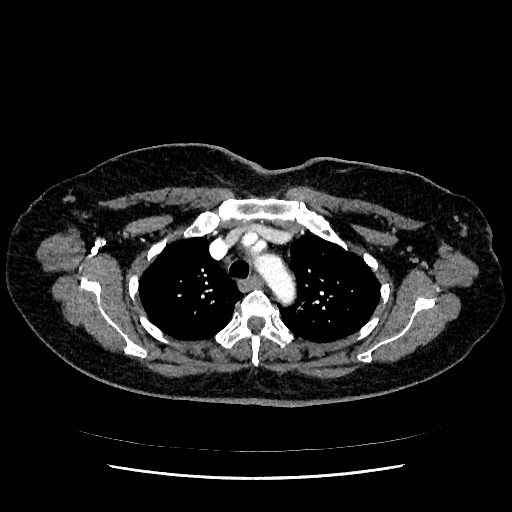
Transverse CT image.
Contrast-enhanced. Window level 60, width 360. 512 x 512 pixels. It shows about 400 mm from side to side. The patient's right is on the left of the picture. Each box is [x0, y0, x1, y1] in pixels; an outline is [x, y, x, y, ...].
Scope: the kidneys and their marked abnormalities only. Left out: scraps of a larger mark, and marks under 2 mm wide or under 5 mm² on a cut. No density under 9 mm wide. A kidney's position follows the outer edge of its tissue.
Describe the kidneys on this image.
The slice lies above the level of the kidneys, by roughly 17 cm; no kidney tissue is cut.